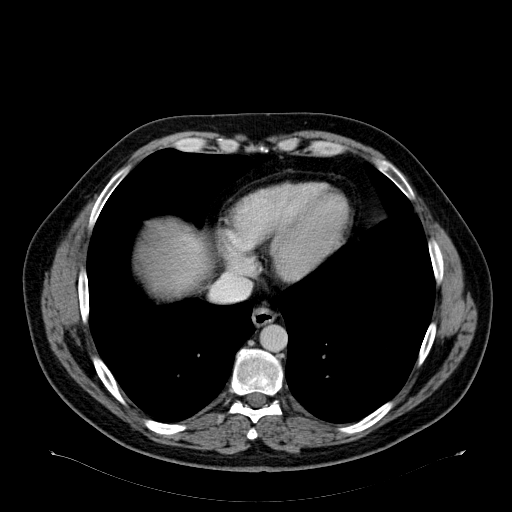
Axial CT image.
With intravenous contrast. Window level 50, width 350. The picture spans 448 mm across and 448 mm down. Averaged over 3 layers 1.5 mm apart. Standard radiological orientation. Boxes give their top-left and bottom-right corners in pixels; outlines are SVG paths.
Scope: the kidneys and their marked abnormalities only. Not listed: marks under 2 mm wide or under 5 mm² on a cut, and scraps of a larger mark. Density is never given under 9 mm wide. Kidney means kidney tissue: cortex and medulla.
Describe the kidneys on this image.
No kidney is on this slice, which lies about 8 cm above the level of the kidneys.